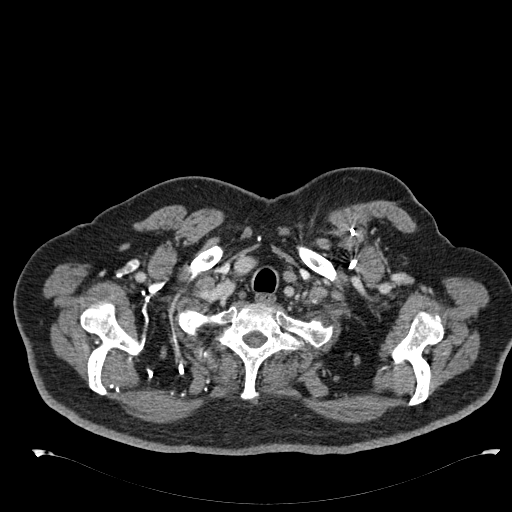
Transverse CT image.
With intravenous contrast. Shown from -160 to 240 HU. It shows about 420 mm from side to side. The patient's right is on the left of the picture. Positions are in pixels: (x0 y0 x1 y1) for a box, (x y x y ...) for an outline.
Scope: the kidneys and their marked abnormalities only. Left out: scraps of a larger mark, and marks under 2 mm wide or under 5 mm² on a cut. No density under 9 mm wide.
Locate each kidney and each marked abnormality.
No kidney is on this slice, which lies about 26 cm above the level of the kidneys.